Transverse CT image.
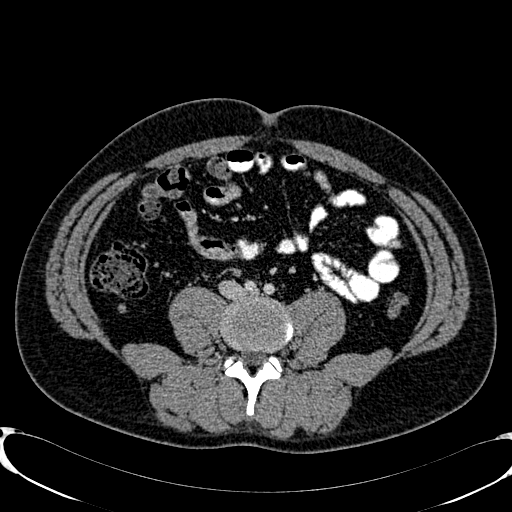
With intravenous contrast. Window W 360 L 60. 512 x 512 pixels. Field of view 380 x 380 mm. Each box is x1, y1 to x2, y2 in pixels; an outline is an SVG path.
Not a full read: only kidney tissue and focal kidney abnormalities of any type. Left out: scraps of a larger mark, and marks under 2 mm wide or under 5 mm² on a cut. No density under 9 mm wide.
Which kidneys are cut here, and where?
This slice is about 5 cm below the level of the kidneys and shows no kidney.
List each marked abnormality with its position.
None.